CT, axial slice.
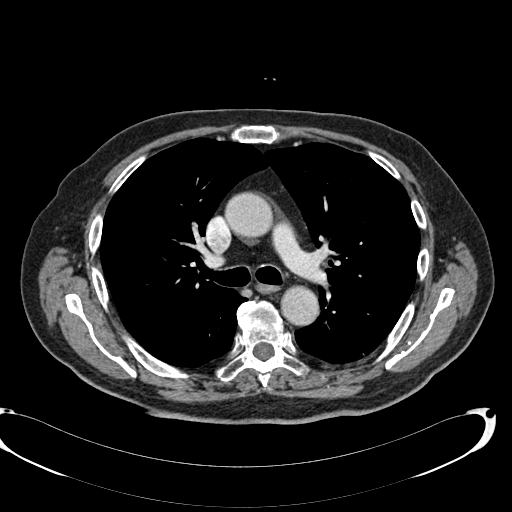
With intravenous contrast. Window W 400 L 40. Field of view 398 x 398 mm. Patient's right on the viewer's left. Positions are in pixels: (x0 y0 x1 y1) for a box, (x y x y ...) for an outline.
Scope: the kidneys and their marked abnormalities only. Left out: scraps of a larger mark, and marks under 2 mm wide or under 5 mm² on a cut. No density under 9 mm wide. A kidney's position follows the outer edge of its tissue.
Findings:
The slice lies above the level of the kidneys, by roughly 16 cm; no kidney tissue is cut.